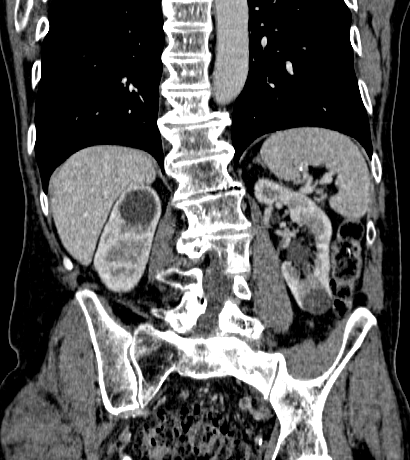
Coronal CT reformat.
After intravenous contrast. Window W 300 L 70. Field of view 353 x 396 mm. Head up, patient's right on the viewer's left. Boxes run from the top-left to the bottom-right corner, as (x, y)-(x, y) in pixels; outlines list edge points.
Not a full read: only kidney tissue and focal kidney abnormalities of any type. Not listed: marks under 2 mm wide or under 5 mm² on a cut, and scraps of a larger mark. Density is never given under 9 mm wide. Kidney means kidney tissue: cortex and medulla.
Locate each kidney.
Right kidney tissue: outline (138, 185) (150, 185) (150, 187) (158, 195) (161, 202) (160, 219) (154, 234) (154, 239) (150, 248) (150, 254) (146, 268) (143, 271) (138, 284) (134, 286) (132, 289) (128, 289) (123, 293) (119, 293) (112, 289) (108, 289) (104, 281) (100, 277) (96, 266) (93, 264) (93, 260) (96, 257) (104, 228) (109, 220) (121, 193) (125, 188) (130, 188) (132, 186). Left kidney tissue: outline (259, 178) (268, 178) (272, 181) (277, 181) (281, 185) (285, 185) (288, 188) (292, 188) (296, 192) (300, 192) (303, 195) (307, 195) (327, 214) (333, 227) (333, 236) (330, 241) (330, 257) (333, 268) (331, 270) (329, 280) (329, 286) (332, 296) (325, 291) (309, 291) (303, 301) (302, 307) (298, 306) (297, 301) (294, 298) (291, 290) (287, 286) (287, 283) (283, 275) (283, 263) (285, 261) (290, 261) (297, 269) (300, 276) (303, 279) (305, 277) (305, 274) (311, 271) (314, 264) (316, 257) (315, 241) (313, 235) (305, 226) (299, 226) (296, 223) (293, 223) (290, 216) (290, 210) (283, 202) (280, 200) (277, 200) (272, 204) (262, 204) (260, 202) (257, 202) (254, 192) (254, 185).
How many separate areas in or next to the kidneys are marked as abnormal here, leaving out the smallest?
Three.
- Right renal abnormality, at (90, 264)-(97, 271); smaller than 5 mm in this plane.
- The right kidney has an abnormality of 3.5 x 3.2 cm, upper pole, outline (134, 190) (148, 191) (154, 197) (156, 202) (156, 214) (148, 227) (141, 227) (140, 225) (125, 225) (124, 224) (125, 221) (120, 216) (119, 207) (121, 202) (129, 191); attenuation near 5 HU, close to water in density.
- Abnormality of the left kidney, lateral lower pole, 2.7 x 2.2 cm, outline (308, 291) (326, 291) (331, 296) (333, 303) (332, 306) (326, 313) (322, 315) (311, 315) (303, 310) (302, 303); attenuation near 20 HU, hypodense to the adjacent parenchyma (90 HU).